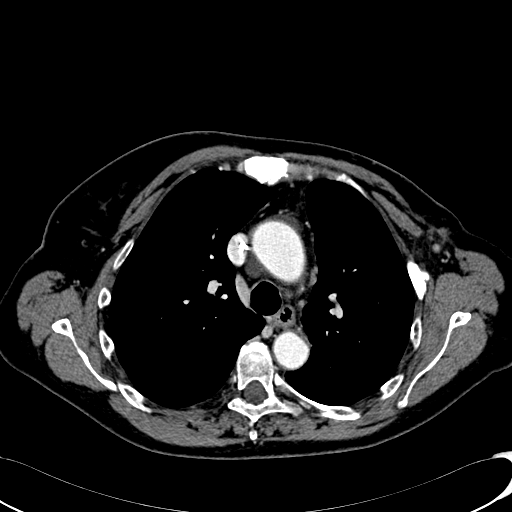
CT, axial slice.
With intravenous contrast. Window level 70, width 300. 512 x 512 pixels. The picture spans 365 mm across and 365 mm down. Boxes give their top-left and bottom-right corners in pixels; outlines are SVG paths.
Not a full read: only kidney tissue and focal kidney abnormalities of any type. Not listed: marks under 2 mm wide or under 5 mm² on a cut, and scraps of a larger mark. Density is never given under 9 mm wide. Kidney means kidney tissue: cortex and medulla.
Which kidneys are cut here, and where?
This slice is roughly 15 cm above the level of the kidneys and shows no kidney.
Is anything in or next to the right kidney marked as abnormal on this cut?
No.
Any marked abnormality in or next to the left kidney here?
No.